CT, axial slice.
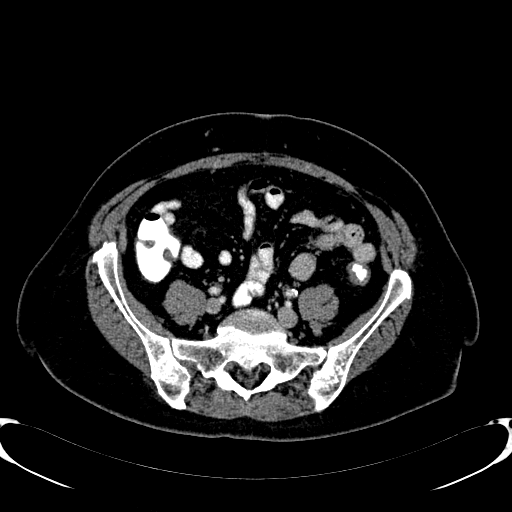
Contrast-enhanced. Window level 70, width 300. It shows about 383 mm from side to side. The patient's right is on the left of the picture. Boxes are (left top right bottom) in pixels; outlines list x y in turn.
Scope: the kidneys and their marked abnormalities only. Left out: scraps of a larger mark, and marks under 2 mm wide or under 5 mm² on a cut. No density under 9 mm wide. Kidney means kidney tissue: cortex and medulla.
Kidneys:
This slice is about 6 cm below the level of the kidneys and shows no kidney.